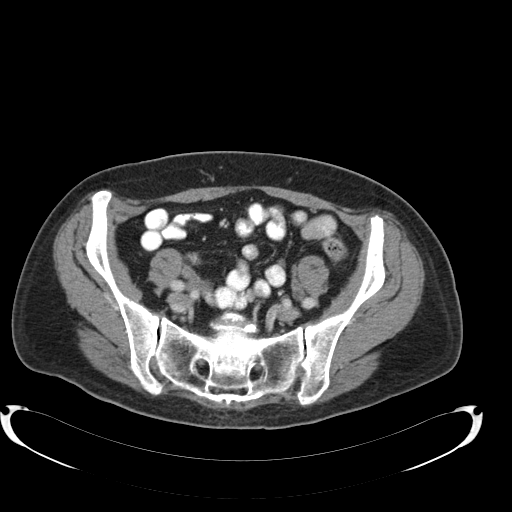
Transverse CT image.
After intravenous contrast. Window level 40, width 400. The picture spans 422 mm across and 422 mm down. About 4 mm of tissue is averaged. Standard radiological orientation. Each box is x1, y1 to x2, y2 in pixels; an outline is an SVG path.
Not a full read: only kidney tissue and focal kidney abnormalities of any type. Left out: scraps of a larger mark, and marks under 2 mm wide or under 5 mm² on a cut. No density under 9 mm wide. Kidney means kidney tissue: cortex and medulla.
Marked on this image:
This slice is about 9 cm below the level of the kidneys and shows no kidney.